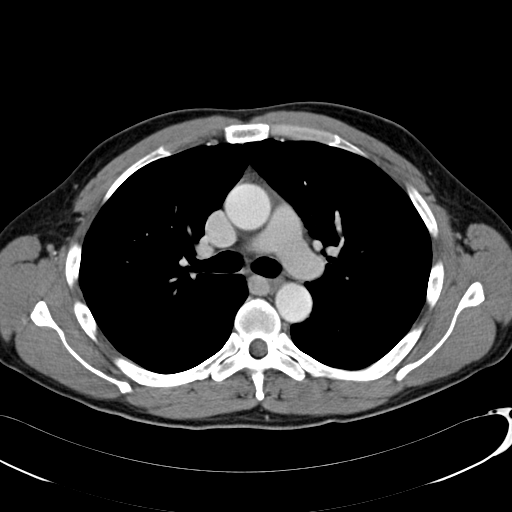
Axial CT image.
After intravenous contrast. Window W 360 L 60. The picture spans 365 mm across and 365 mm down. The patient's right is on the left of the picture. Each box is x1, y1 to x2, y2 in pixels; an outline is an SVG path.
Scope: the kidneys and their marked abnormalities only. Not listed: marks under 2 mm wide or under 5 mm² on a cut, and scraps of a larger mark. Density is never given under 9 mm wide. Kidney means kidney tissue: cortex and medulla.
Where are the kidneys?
This slice is roughly 18 cm above the level of the kidneys and shows no kidney.
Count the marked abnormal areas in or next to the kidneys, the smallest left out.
None.